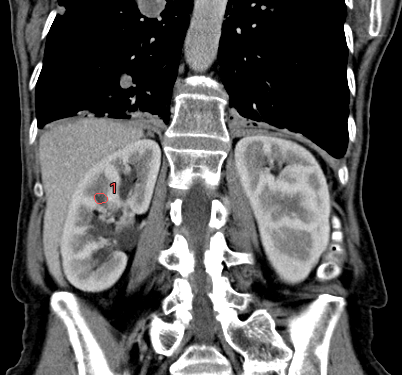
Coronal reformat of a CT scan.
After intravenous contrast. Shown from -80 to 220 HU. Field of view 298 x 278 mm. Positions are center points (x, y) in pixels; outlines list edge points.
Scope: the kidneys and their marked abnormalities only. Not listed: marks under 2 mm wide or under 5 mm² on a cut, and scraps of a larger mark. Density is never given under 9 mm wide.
Right kidney tissue: outline (142, 140) (154, 141) (161, 149) (161, 164) (159, 173) (157, 175) (157, 180) (148, 208) (137, 216) (130, 216) (128, 213) (127, 197) (137, 179) (136, 172) (133, 168) (130, 173) (123, 174) (121, 176) (121, 204) (118, 224) (114, 225) (103, 223) (96, 234) (99, 239) (108, 240) (108, 244) (100, 249) (95, 255) (95, 256) (98, 258) (104, 257) (113, 249) (121, 249) (127, 256) (127, 263) (124, 271) (117, 282) (112, 287) (104, 291) (86, 292) (76, 288) (70, 283) (66, 276) (63, 268) (62, 250) (63, 238) (68, 219) (70, 204) (76, 186) (86, 172) (107, 155) (129, 144). Left kidney tissue: outline (243, 137) (276, 137) (294, 143) (304, 148) (314, 158) (321, 167) (326, 178) (327, 186) (329, 188) (331, 205) (329, 242) (317, 265) (311, 271) (307, 278) (300, 283) (290, 284) (282, 280) (272, 267) (265, 252) (264, 245) (260, 235) (259, 226) (245, 193) (244, 186) (241, 180) (241, 175) (235, 160) (235, 148) (238, 142).
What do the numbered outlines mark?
1. 8 x 6 mm abnormality of the right kidney, mid portion.